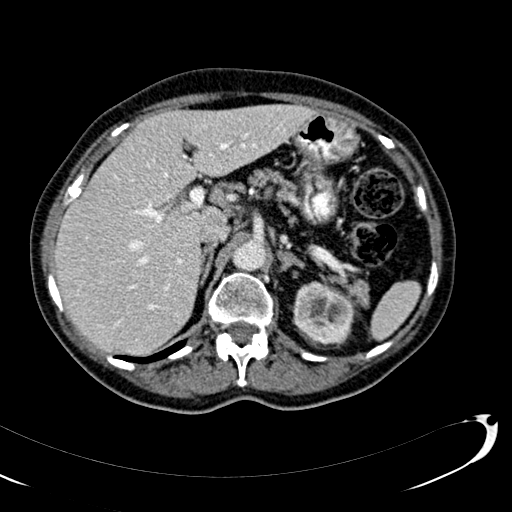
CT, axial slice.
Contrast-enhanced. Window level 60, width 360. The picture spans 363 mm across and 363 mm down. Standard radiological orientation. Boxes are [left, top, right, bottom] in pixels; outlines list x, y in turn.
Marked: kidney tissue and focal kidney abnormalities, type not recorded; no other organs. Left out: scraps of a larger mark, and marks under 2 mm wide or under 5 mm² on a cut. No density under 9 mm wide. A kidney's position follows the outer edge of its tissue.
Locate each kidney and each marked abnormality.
The right kidney is not seen on this cut. The left renal parenchyma is at [291, 280, 357, 346]; the slice crosses its upper pole.
No lesion is recorded in the left kidney on this cut.